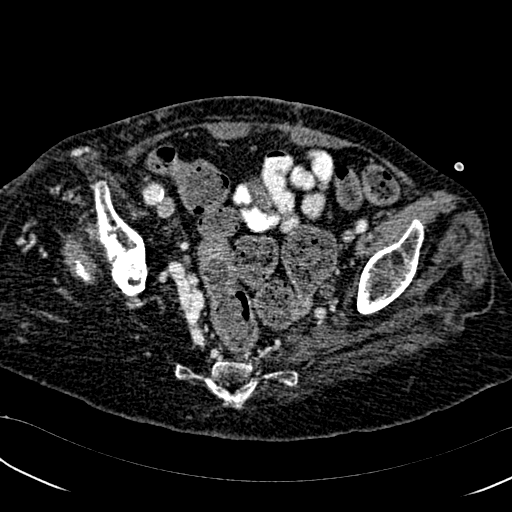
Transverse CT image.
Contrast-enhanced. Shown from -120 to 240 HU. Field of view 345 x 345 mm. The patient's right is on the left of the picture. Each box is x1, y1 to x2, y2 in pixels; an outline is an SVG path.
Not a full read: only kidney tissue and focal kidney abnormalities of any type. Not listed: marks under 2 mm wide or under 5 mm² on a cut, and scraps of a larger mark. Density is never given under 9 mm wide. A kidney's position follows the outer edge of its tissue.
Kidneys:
No kidney is on this slice, which lies roughly 14 cm below the level of the kidney.